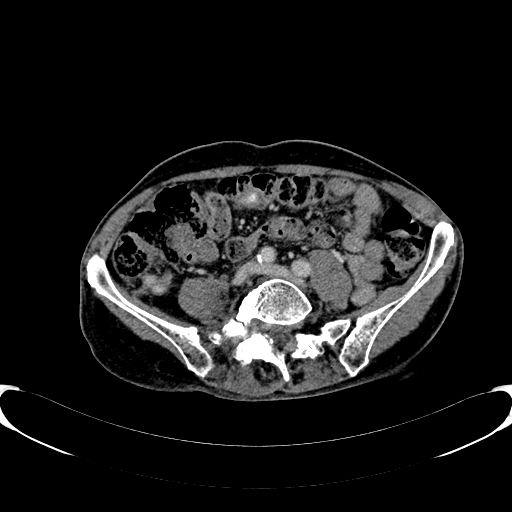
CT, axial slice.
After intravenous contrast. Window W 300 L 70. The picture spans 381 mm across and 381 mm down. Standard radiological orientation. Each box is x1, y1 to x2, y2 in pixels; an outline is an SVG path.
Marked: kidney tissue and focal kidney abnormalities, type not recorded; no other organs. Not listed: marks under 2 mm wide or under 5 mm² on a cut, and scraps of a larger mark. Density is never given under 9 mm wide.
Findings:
This slice is less than 3 cm below the level of the kidneys and shows no kidney.